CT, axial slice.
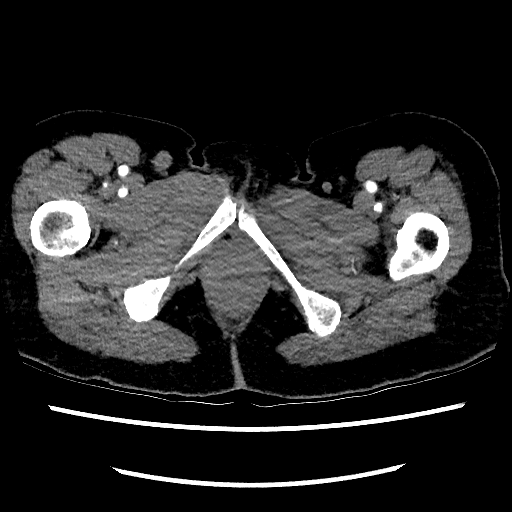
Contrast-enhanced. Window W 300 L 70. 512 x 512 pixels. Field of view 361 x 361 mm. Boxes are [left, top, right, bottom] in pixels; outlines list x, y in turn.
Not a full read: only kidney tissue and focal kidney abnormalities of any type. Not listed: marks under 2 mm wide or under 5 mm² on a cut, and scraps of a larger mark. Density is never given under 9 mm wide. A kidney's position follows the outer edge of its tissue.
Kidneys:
The slice lies below the level of the kidneys, by about 19 cm; no kidney tissue is cut.